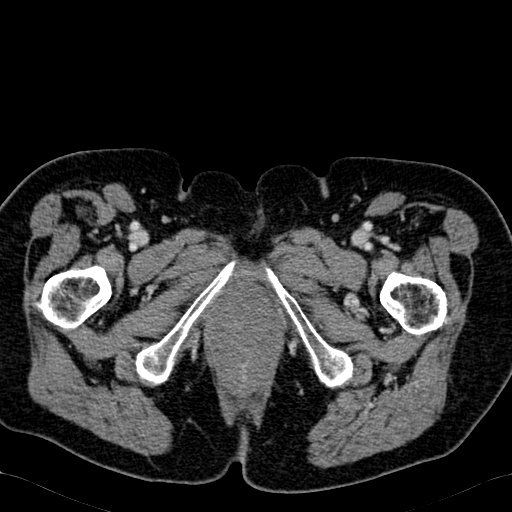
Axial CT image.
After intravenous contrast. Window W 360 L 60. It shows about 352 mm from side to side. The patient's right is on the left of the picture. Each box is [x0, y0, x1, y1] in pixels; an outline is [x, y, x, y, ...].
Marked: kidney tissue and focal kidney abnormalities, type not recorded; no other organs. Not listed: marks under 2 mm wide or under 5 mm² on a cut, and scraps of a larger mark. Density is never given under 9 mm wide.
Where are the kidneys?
The slice lies below the level of the kidney, by roughly 21 cm; no kidney tissue is cut.
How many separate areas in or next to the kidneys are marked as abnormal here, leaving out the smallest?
None.